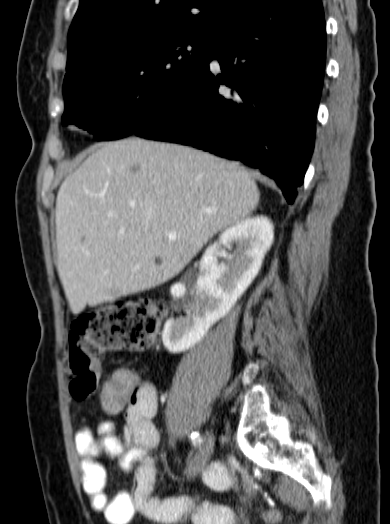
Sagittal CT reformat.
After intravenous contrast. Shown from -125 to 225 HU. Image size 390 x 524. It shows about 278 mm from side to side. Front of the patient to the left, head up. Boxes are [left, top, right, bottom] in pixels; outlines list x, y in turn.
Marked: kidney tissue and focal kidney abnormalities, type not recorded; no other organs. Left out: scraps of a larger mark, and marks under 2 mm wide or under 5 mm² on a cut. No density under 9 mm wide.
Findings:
Right kidney tissue: [160, 215, 276, 355].